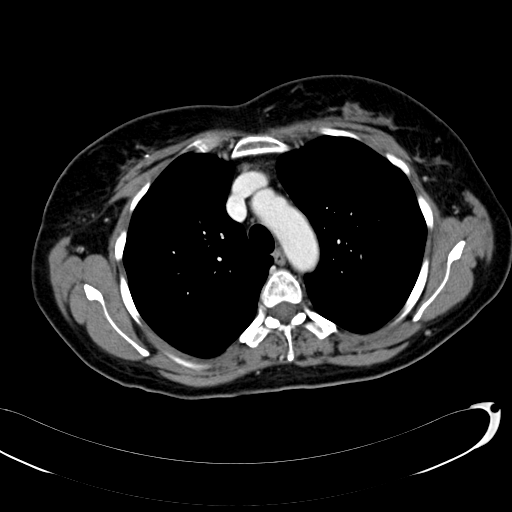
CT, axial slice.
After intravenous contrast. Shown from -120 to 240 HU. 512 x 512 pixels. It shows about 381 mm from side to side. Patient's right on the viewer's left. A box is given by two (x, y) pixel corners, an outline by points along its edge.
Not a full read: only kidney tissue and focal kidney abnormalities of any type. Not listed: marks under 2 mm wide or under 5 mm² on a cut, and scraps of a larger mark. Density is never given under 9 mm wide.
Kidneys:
No kidney is on this slice, which lies about 20 cm above the level of the kidneys.